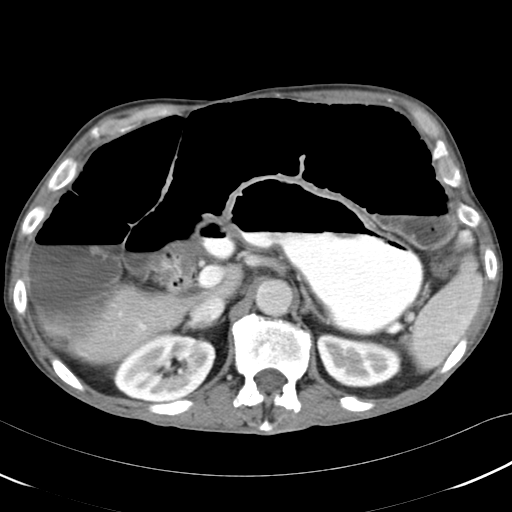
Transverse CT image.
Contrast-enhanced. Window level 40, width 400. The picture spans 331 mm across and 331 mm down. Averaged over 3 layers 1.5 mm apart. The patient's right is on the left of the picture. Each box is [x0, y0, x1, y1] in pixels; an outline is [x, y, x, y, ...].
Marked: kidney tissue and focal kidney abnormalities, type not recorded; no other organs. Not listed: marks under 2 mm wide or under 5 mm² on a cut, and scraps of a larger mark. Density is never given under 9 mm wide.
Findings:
Right kidney tissue: outline [170, 335, 182, 338, 191, 338, 200, 342, 206, 342, 215, 351, 215, 360, 212, 368, 200, 386, 194, 391, 188, 393, 179, 399, 174, 399, 166, 402, 138, 399, 133, 396, 125, 394, 121, 391, 116, 383, 116, 378, 119, 369, 126, 359, 152, 342]. Left kidney tissue: outline [324, 337, 333, 337, 337, 339, 350, 339, 366, 345, 373, 345, 386, 351, 389, 351, 393, 353, 398, 359, 398, 370, 389, 378, 383, 380, 380, 383, 375, 383, 368, 386, 352, 386, 340, 383, 334, 379, 320, 358, 318, 341]; the slice crosses its upper third.
No focal abnormality is marked in either kidney on this image.